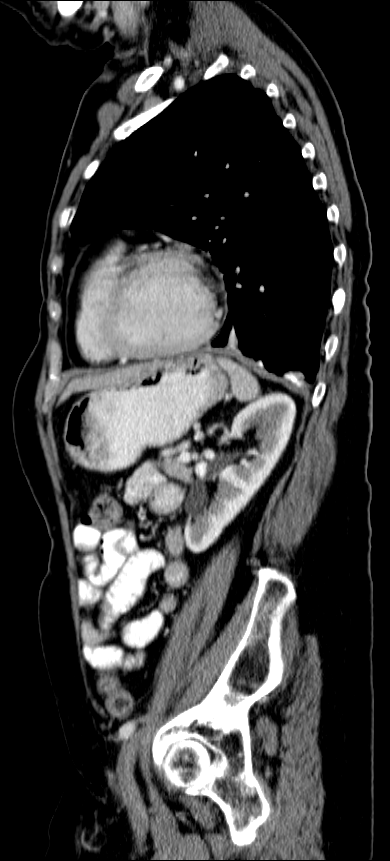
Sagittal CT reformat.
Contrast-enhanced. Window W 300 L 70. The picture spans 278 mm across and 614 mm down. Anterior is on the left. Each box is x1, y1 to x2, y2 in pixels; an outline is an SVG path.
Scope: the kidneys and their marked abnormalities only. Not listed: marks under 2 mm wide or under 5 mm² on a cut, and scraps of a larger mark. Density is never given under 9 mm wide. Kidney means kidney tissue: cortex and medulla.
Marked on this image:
Left kidney tissue: x1=183 y1=390 x2=298 y2=555.
No focal lesion is recorded in the left kidney on this cut.